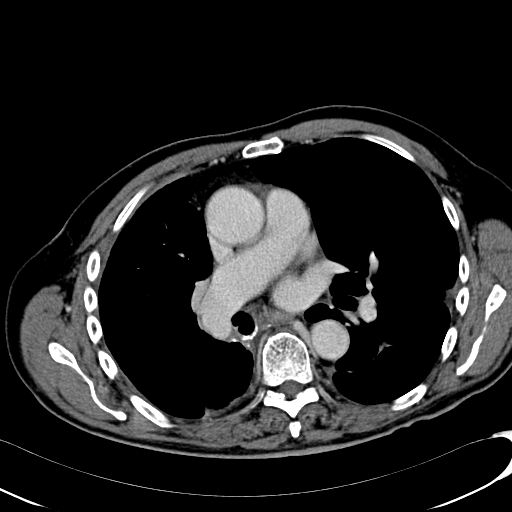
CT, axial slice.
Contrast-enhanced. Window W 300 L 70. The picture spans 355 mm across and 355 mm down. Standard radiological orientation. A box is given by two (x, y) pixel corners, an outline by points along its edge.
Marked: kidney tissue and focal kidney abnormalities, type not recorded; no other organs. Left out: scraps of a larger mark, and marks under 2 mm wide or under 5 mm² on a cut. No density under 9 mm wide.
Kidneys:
This slice is roughly 13 cm above the level of the kidneys and shows no kidney.